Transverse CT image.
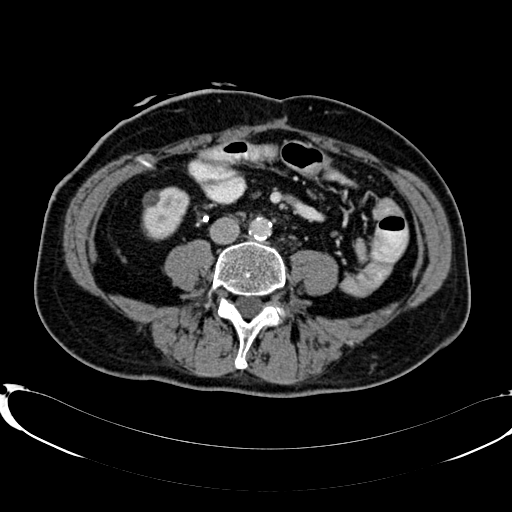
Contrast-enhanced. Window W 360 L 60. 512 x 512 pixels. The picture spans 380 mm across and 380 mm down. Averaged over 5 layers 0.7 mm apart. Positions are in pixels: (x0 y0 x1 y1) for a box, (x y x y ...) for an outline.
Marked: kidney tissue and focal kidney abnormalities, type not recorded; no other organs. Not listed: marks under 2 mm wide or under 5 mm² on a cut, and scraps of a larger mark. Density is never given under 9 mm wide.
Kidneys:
Right kidney tissue: outline (167 187 177 187 178 189 185 191 189 195 190 205 187 208 185 216 183 217 178 229 170 237 163 238 162 240 155 240 154 238 148 237 146 231 143 229 142 219 144 209 155 206 160 200 161 191 166 189), cut through its lower pole. No left kidney on this image.
The right kidney has a focal lesion of 18 x 13 mm, anterolateral part, at (140 188 162 210); mean about 10 HU, close to water in density.